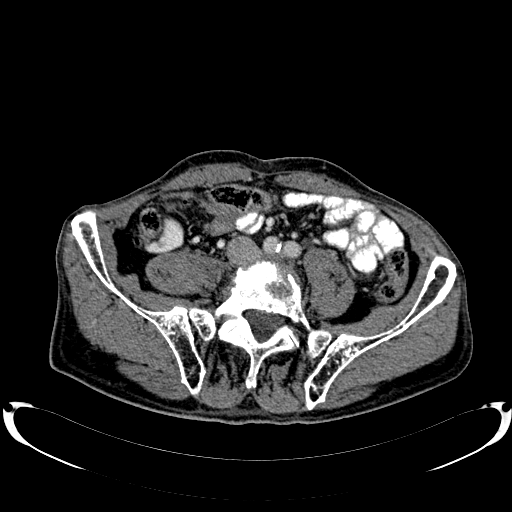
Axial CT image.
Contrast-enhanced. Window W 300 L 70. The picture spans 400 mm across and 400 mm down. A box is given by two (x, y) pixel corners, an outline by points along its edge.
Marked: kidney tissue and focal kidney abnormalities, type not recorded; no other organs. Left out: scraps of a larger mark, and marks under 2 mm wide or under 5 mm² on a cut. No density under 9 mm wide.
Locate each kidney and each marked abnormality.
The slice lies below the level of the kidneys, by about 3 cm; no kidney tissue is cut.